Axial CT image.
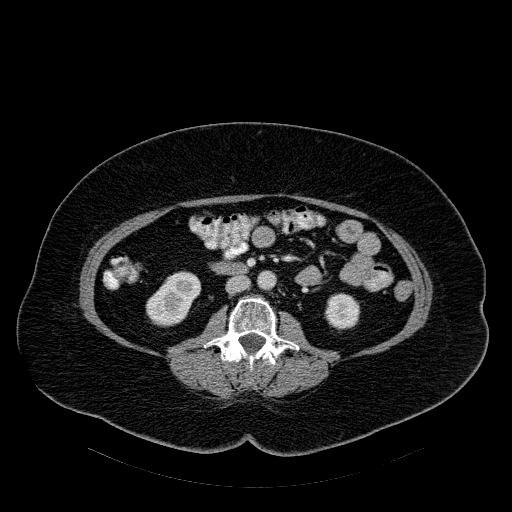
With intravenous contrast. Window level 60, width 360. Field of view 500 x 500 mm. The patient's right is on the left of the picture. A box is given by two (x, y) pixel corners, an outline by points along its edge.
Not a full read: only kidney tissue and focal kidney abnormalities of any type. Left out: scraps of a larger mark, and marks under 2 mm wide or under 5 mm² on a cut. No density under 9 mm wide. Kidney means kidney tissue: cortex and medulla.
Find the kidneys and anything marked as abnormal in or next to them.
Right kidney tissue: (145, 271)-(202, 326); the slice crosses its lower third. Left kidney (325, 293)-(361, 330); the slice crosses its lower third.
No lesion is recorded in either kidney on this cut.